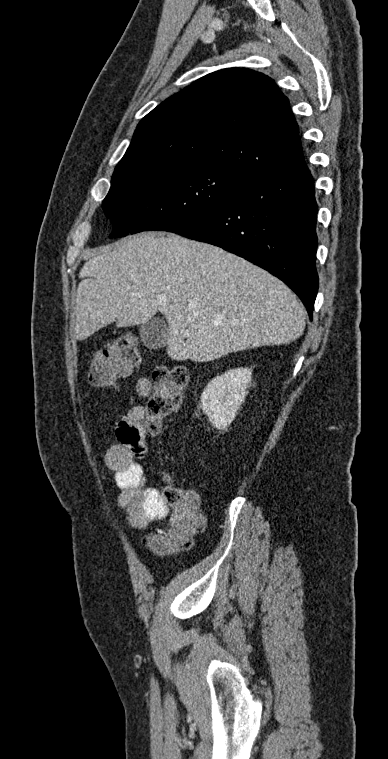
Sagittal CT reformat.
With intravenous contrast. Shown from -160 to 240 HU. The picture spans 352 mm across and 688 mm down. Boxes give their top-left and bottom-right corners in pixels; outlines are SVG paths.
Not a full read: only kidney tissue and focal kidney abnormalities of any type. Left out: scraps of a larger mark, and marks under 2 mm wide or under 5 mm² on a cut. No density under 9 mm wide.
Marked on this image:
Right kidney tissue: outline M231 369L249 370L251 373V380L249 383L247 393L238 407L237 414L232 421L231 425L227 429H217L207 419V415L205 414L201 406V395L205 392L206 387L212 380L221 374L228 372Z.
The right kidney shows no marked focal abnormality here.